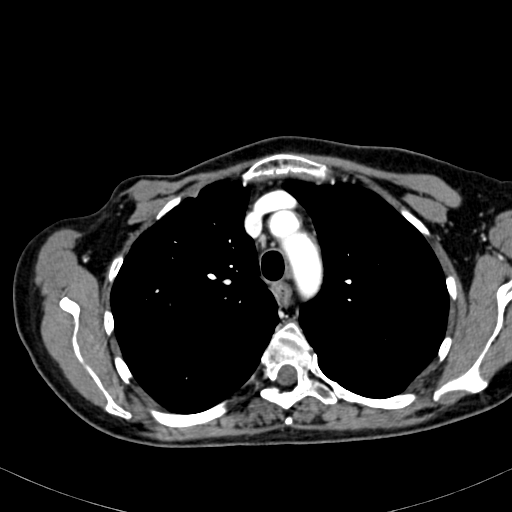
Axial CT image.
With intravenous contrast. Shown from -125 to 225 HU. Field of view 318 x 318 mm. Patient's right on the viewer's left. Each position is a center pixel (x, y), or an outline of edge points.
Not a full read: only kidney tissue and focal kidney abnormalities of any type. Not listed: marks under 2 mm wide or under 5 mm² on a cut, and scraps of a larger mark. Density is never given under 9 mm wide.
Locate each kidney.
No kidney is on this slice, which lies about 19 cm above the level of the kidneys.
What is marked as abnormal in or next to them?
None.